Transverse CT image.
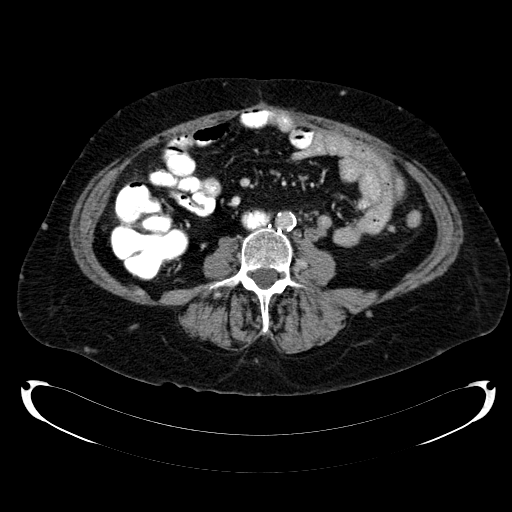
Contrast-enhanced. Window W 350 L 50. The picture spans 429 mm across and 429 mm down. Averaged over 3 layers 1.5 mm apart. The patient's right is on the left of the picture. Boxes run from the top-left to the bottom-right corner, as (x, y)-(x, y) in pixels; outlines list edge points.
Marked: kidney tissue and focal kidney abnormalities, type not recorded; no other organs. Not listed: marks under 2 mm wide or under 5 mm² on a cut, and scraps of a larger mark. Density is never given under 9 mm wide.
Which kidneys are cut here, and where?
The slice lies below the level of the kidney, by less than 3 cm; no kidney tissue is cut.
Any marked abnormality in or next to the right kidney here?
No.
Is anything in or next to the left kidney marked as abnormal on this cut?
No.